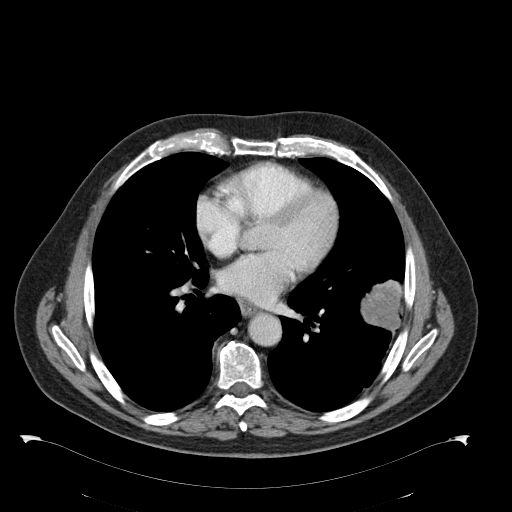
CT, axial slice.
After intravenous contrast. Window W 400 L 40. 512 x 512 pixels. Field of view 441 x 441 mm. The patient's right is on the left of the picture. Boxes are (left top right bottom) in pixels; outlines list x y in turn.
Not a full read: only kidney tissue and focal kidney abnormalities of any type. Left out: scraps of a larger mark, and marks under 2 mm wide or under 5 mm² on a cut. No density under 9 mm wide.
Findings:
No kidney is on this slice, which lies roughly 9 cm above the level of the kidneys.